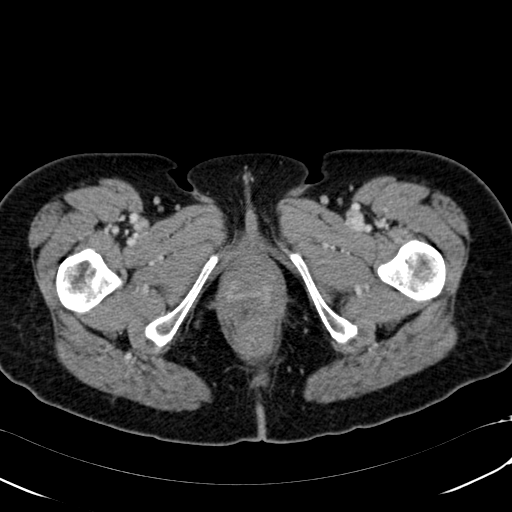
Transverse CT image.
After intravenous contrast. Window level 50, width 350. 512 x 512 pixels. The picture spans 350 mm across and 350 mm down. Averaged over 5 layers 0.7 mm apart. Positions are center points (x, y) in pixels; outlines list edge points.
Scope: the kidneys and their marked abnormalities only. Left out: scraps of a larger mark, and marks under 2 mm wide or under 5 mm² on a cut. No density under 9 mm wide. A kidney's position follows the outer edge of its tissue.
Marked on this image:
The slice lies below the level of the kidneys, by roughly 21 cm; no kidney tissue is cut.